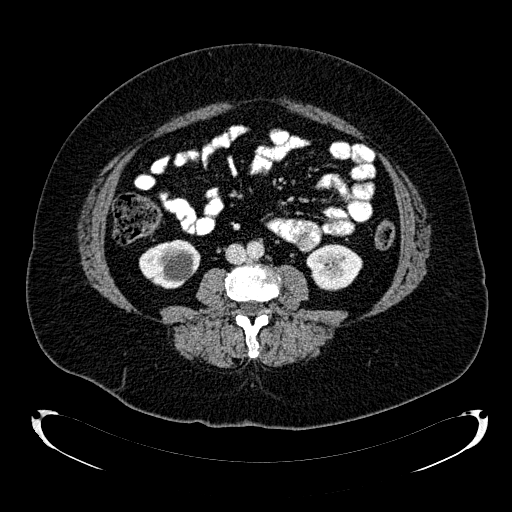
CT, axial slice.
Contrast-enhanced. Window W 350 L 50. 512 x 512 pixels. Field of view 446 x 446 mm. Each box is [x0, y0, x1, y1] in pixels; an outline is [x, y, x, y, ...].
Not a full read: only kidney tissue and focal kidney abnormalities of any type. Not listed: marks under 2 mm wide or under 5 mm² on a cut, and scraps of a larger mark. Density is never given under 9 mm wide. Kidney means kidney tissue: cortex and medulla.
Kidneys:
Right kidney tissue: outline [173, 240, 182, 240, 191, 245, 199, 253, 200, 263, 197, 269, 193, 271, 194, 259, 190, 253, 181, 251, 179, 254, 173, 256, 163, 269, 163, 277, 169, 282, 182, 283, 176, 288, 170, 289, 156, 285, 154, 283, 154, 276, 150, 279, 147, 278, 140, 267, 140, 261, 141, 257, 150, 249, 163, 243, 171, 242], at the level of its lower third. The left renal parenchyma is at [305, 243, 364, 291]; the slice crosses its lower third.
6 x 4 mm focal abnormality of the right kidney, posterolateral part, at [148, 275, 156, 283]. 32 x 24 mm focal abnormality of the right kidney, medial part, at [162, 250, 195, 283]; attenuation near 10 HU, darker than the nearby kidney tissue (about 160 HU).
The left kidney shows no marked focal abnormality here.
Summary: two marked focal abnormalities; the largest, on the right, measures 32 x 24 mm.